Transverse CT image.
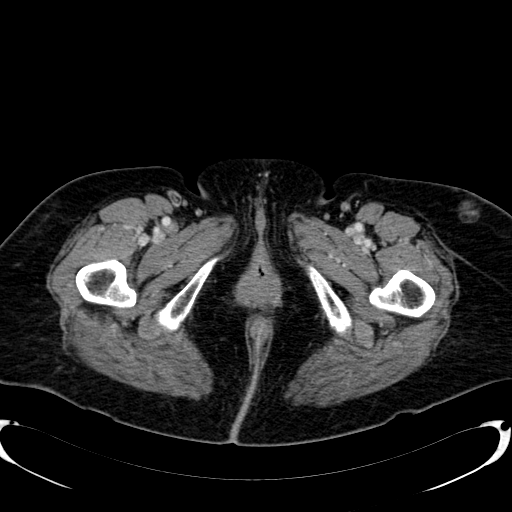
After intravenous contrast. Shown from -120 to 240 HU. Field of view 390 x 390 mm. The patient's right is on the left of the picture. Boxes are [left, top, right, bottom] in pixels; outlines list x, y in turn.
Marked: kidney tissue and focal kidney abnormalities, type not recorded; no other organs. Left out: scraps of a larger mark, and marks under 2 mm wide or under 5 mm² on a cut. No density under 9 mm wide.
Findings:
The slice lies below the level of the kidney, by about 22 cm; no kidney tissue is cut.